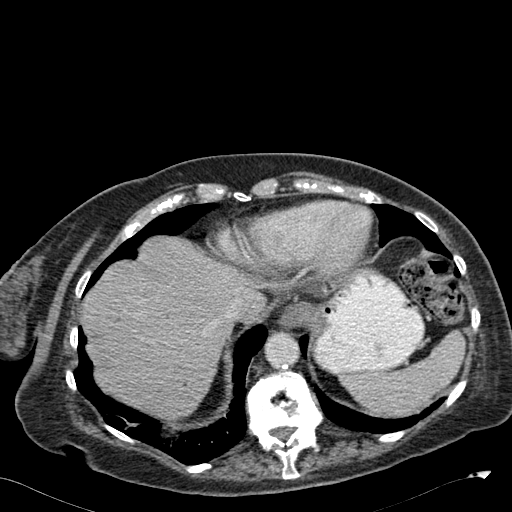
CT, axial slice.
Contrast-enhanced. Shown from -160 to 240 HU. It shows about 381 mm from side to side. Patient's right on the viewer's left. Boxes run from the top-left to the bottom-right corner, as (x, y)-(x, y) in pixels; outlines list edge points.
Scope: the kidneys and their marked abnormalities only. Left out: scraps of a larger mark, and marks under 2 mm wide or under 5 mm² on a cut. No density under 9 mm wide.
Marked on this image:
This slice is less than 3 cm above the level of the kidneys and shows no kidney.